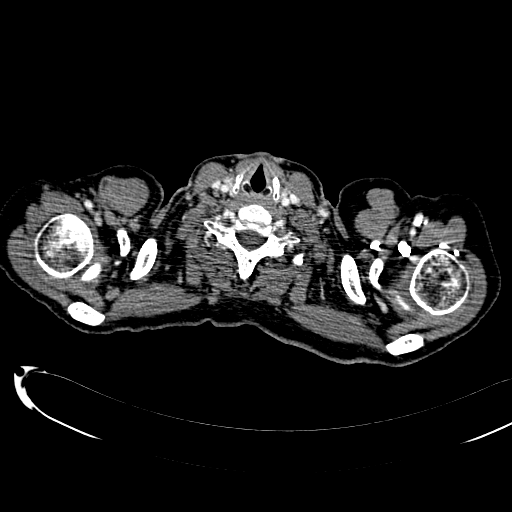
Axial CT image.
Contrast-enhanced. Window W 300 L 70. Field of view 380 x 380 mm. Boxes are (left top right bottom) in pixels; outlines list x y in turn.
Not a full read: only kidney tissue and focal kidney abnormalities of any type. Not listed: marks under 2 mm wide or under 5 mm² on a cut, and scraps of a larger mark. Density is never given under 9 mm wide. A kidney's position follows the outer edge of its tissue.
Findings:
No kidney is on this slice, which lies about 26 cm above the level of the kidneys.